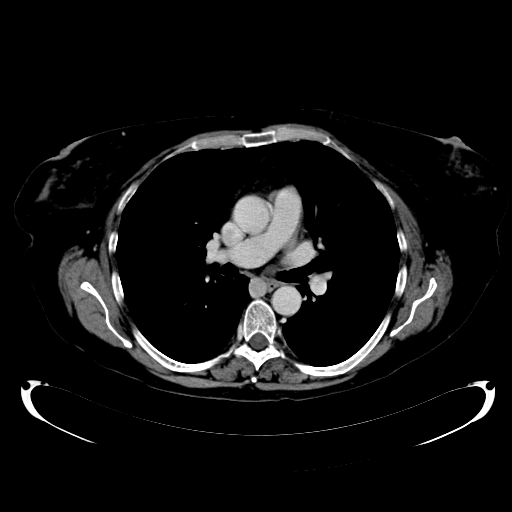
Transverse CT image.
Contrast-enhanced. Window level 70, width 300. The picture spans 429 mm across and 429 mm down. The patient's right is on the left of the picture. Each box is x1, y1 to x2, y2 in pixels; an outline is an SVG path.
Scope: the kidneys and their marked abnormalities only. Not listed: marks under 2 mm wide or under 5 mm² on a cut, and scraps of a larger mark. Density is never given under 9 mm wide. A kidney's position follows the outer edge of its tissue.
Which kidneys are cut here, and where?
The slice lies above the level of the kidney, by about 14 cm; no kidney tissue is cut.
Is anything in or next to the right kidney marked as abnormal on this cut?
No.
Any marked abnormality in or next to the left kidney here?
No.